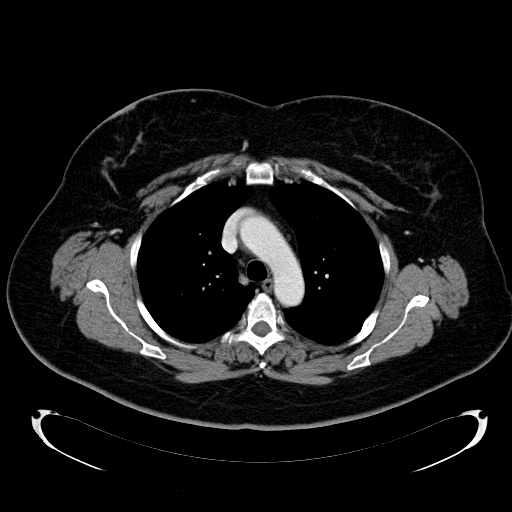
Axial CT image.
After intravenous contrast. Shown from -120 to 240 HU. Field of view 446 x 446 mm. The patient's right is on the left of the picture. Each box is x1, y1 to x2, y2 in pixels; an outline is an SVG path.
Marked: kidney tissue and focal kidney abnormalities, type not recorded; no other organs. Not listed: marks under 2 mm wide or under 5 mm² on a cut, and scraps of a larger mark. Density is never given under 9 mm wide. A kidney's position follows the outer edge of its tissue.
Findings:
No kidney is on this slice, which lies about 20 cm above the level of the kidneys.